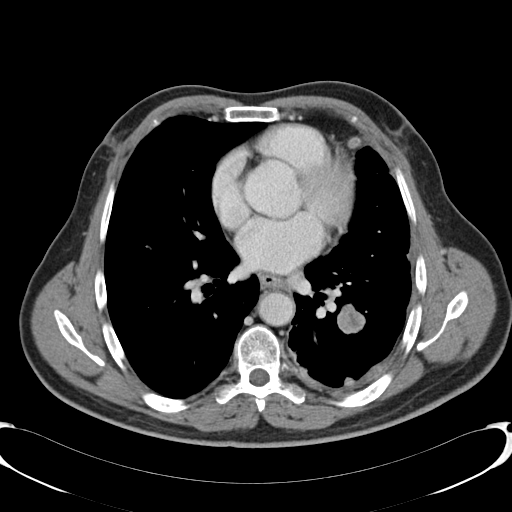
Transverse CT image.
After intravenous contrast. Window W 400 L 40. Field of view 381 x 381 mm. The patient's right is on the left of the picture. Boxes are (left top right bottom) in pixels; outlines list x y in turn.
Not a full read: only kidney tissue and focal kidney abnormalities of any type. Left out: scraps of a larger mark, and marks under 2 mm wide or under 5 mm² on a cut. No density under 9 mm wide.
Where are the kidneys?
The slice lies above the level of the kidneys, by about 14 cm; no kidney tissue is cut.
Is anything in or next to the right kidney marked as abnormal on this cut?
No.
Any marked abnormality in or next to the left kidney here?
No.